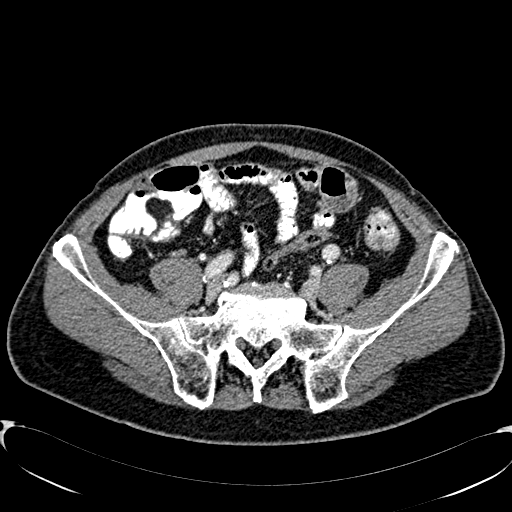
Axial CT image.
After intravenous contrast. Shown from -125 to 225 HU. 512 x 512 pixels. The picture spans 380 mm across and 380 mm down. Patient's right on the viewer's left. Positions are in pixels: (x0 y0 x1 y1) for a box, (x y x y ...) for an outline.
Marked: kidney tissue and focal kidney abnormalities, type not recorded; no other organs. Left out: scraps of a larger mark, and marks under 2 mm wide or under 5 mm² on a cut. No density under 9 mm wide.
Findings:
No kidney is on this slice, which lies about 8 cm below the level of the kidney.